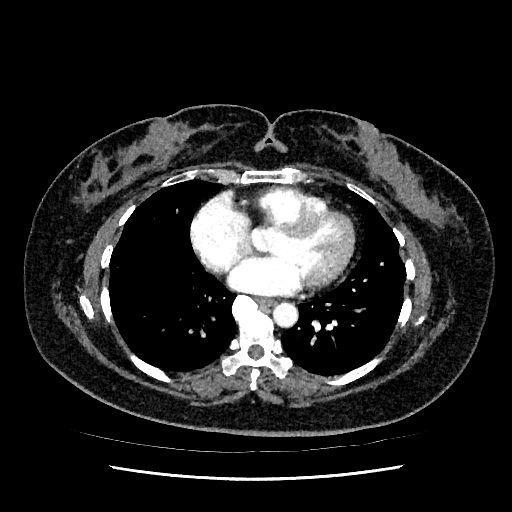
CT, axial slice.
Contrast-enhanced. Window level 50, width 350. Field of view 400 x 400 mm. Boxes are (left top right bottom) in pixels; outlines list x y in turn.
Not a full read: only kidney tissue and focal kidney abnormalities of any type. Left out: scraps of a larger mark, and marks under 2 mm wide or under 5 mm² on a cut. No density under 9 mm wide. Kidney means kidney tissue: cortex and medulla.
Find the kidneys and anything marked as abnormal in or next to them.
This slice is roughly 9 cm above the level of the kidneys and shows no kidney.